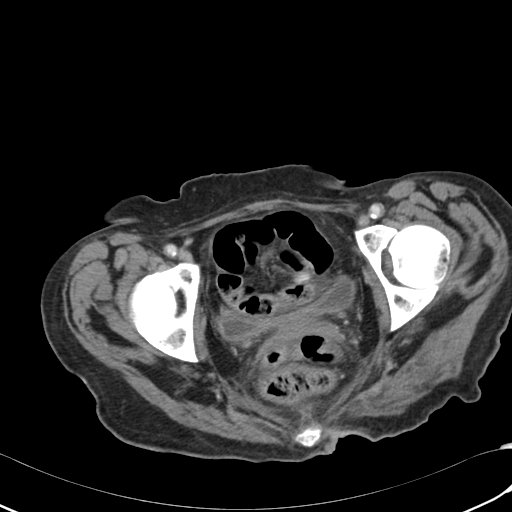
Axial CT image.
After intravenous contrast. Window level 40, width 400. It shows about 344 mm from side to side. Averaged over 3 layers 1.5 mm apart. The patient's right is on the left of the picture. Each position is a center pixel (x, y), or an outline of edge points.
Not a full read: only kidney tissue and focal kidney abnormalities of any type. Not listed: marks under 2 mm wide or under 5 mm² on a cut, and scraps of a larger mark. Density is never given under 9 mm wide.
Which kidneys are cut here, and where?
This slice is about 15 cm below the level of the kidneys and shows no kidney.
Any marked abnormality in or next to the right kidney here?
No.
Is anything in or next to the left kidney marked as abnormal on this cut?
No.